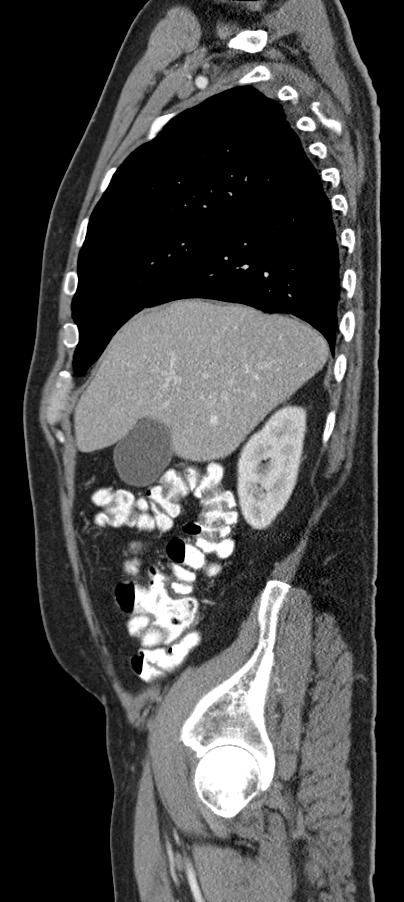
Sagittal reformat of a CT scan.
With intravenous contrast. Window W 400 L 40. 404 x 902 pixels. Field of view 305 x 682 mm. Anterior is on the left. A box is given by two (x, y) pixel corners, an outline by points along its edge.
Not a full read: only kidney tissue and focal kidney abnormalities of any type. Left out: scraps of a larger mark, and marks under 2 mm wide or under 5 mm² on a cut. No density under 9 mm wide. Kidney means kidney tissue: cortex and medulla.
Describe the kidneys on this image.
Right kidney (235, 405)-(308, 532).
No focal abnormality is marked in the right kidney on this image.